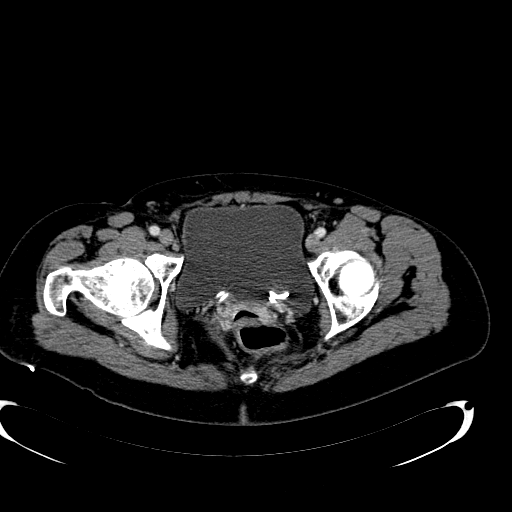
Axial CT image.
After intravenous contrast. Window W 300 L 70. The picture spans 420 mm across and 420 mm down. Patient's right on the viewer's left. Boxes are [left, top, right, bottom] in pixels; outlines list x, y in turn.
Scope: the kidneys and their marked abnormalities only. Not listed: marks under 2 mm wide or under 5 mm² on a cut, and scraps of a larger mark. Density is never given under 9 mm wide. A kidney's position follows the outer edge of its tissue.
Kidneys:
The slice lies below the level of the kidneys, by roughly 18 cm; no kidney tissue is cut.